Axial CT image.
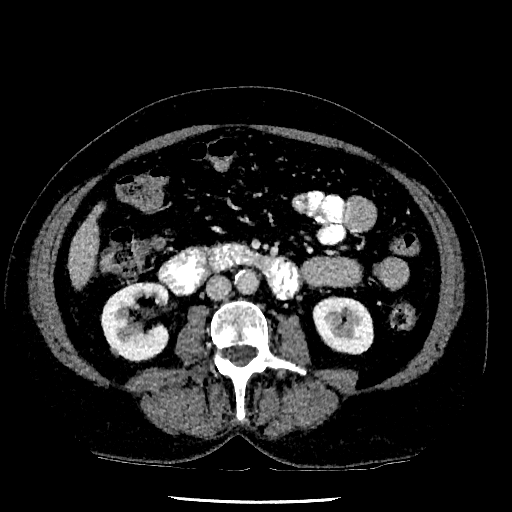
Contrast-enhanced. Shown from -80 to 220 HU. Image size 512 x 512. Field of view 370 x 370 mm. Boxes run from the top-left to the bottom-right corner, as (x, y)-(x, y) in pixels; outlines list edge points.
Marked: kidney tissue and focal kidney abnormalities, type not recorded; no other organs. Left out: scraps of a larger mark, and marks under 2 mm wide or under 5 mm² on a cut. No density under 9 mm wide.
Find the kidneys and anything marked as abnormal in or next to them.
Right kidney tissue: outline (142, 283) (154, 283) (154, 285) (164, 286) (163, 287) (167, 290) (167, 300) (166, 302) (161, 303) (158, 301) (156, 296) (143, 296) (137, 300) (127, 311) (126, 317) (131, 323) (142, 327) (148, 332) (155, 331) (158, 328) (165, 329) (167, 332) (167, 342) (162, 349) (152, 357) (141, 361) (133, 361) (122, 355) (114, 353) (107, 341) (105, 332) (102, 328) (101, 317) (103, 309) (108, 302) (108, 299) (112, 298) (118, 292) (134, 284). Left kidney tissue: outline (327, 298) (348, 298) (361, 303) (367, 308) (372, 319) (373, 339) (369, 348) (366, 351) (358, 354) (352, 354) (342, 350) (337, 350) (330, 347) (323, 339) (315, 323) (313, 312) (317, 305), at the level of its lower pole.
No lesion is recorded in either kidney on this cut.